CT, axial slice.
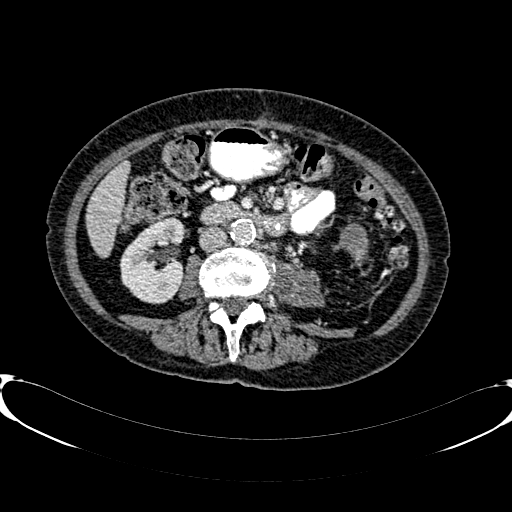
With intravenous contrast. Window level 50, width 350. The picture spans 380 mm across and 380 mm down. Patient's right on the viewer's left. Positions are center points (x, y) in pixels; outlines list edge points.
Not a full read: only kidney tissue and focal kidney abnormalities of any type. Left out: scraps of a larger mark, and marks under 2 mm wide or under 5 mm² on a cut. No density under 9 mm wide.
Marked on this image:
Right kidney tissue: outline (166, 220) (178, 220) (181, 222) (183, 229) (185, 230) (185, 236) (183, 237) (181, 243) (171, 241) (163, 241) (157, 243) (148, 253) (147, 260) (149, 263) (155, 263) (155, 268) (157, 271) (161, 271) (168, 264) (181, 263) (182, 280) (177, 292) (166, 302) (147, 303) (137, 298) (125, 286) (123, 282) (123, 277) (121, 276) (120, 260) (124, 254) (125, 249) (140, 235) (140, 233) (142, 233) (150, 226), at the level of its middle third. There is no left kidney.
No focal abnormality is marked in the right kidney on this image.